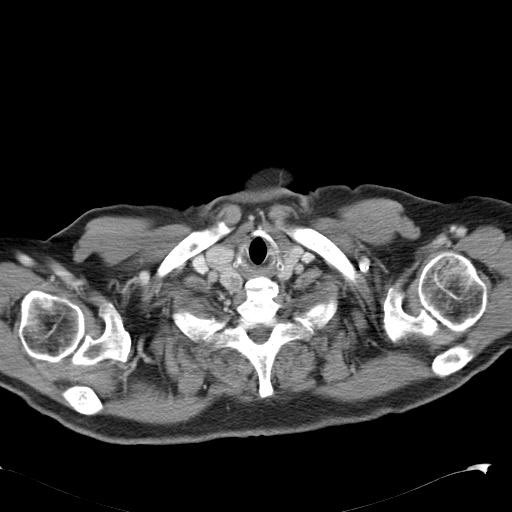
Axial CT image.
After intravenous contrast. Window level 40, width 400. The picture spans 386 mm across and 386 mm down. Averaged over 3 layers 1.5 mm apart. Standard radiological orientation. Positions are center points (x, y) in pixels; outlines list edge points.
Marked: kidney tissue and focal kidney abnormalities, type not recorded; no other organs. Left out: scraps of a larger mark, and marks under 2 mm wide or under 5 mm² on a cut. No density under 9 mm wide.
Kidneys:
This slice is roughly 31 cm above the level of the kidney and shows no kidney.